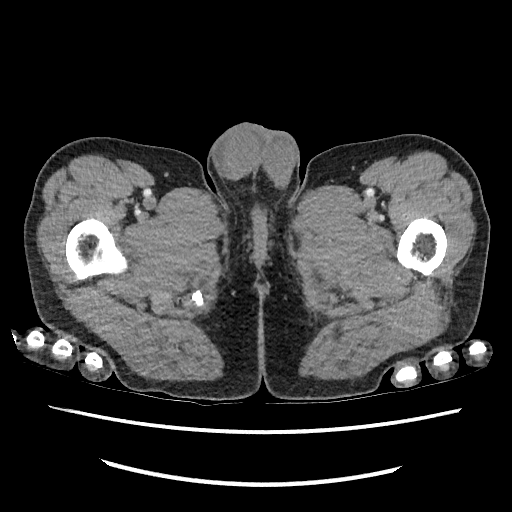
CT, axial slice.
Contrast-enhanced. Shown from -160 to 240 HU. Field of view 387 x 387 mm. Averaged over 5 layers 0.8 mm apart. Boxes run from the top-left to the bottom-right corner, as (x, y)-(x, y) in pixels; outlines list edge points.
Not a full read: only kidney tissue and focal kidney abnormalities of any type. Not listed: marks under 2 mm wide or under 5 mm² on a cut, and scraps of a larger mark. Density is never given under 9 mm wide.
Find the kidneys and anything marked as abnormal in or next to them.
This slice is roughly 26 cm below the level of the kidney and shows no kidney.